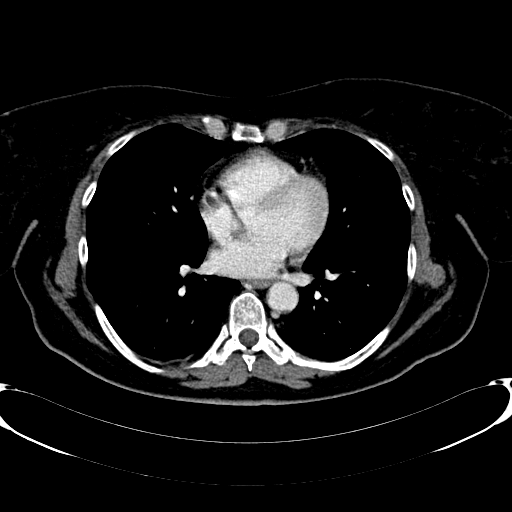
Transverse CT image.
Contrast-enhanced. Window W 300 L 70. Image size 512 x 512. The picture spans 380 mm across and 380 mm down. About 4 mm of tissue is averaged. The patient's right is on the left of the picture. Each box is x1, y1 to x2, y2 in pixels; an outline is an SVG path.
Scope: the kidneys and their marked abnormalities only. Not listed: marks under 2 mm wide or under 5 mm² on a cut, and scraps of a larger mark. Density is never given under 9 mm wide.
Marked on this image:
The slice lies above the level of the kidney, by about 12 cm; no kidney tissue is cut.